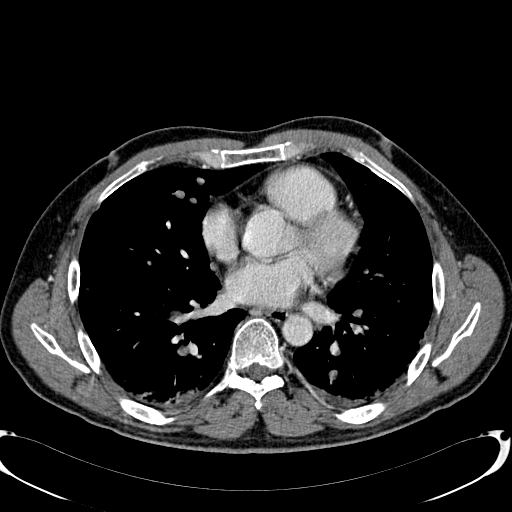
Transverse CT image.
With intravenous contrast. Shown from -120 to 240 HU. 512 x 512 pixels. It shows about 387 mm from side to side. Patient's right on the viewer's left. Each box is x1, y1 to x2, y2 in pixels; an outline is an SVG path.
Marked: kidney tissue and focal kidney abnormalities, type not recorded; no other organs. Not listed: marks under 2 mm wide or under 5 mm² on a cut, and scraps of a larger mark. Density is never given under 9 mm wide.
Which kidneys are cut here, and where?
No kidney is on this slice, which lies about 11 cm above the level of the kidney.
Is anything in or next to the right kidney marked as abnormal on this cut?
No.
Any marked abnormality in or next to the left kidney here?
No.